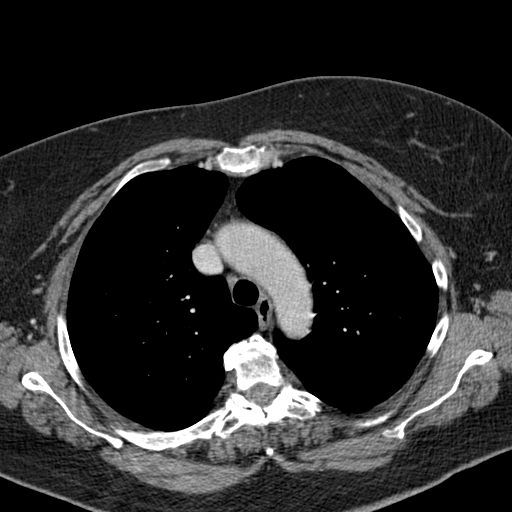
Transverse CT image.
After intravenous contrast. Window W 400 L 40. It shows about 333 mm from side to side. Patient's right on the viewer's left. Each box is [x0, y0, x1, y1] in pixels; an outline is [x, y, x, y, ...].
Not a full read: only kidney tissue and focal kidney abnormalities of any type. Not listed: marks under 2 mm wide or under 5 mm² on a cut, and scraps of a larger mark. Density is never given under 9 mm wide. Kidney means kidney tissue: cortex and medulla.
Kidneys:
This slice is roughly 18 cm above the level of the kidneys and shows no kidney.